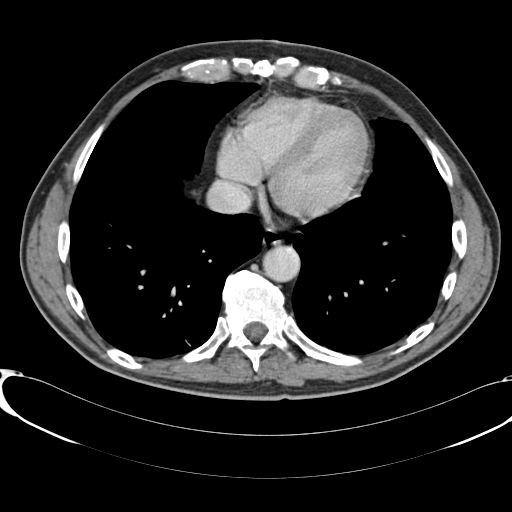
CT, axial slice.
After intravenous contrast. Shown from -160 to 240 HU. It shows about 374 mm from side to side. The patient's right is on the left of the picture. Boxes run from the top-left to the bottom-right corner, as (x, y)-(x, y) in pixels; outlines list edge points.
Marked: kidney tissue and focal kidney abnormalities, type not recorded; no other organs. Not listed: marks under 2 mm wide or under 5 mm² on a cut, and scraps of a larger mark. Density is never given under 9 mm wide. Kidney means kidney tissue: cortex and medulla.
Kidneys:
No kidney is on this slice, which lies roughly 6 cm above the level of the kidneys.